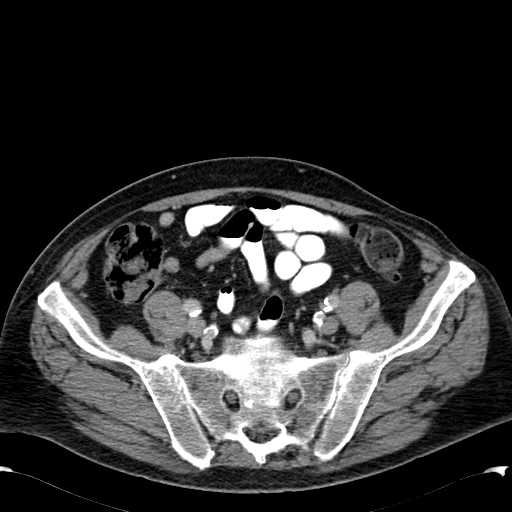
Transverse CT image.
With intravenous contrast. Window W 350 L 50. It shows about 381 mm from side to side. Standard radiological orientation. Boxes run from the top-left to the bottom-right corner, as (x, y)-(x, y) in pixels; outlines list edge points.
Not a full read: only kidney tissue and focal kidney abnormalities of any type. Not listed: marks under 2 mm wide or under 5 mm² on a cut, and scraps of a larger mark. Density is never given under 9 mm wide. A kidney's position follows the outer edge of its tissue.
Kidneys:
The slice lies below the level of the kidneys, by roughly 9 cm; no kidney tissue is cut.